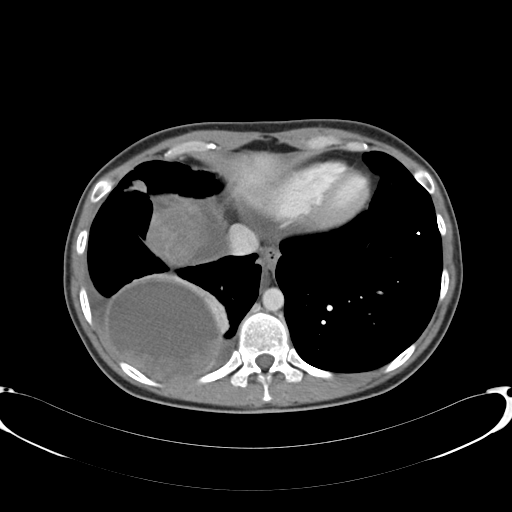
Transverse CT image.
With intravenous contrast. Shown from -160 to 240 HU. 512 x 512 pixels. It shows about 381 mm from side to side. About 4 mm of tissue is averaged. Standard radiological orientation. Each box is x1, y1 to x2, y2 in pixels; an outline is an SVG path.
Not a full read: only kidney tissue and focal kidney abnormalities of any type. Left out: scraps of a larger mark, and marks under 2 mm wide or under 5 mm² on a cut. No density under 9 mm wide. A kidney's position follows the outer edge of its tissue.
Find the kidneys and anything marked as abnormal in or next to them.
The slice lies above the level of the kidneys, by about 4 cm; no kidney tissue is cut.